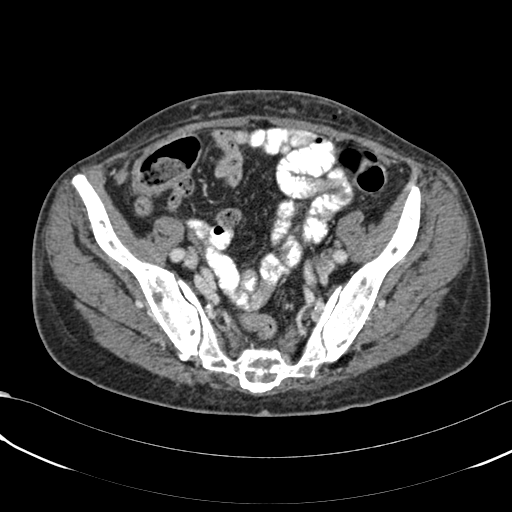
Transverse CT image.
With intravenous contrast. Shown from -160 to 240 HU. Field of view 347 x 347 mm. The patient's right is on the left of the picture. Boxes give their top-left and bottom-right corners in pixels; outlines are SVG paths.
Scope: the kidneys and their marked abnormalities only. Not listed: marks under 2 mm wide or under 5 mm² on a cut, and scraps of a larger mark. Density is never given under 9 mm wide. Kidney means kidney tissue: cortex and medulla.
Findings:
No kidney is on this slice, which lies about 8 cm below the level of the kidneys.